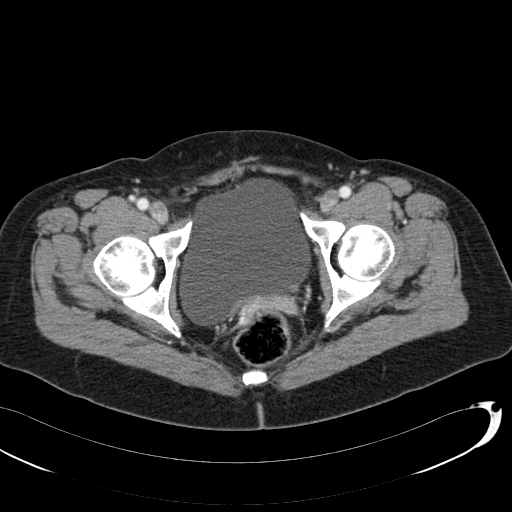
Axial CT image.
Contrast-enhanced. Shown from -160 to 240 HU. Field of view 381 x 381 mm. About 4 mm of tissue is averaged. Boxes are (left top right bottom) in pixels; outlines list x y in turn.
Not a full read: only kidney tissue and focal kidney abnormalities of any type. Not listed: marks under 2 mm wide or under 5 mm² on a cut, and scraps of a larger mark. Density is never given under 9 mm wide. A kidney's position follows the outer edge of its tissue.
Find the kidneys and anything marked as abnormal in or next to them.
No kidney is on this slice, which lies roughly 15 cm below the level of the kidneys.